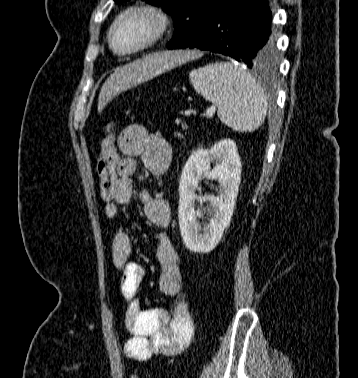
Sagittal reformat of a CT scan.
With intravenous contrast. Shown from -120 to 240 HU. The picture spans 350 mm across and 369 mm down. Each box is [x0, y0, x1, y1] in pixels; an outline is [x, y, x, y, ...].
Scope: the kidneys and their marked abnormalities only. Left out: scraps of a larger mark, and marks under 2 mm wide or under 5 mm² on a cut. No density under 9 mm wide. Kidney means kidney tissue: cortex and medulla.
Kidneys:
The left renal parenchyma is at [176, 136, 243, 254].
No focal abnormality is marked in the left kidney on this image.